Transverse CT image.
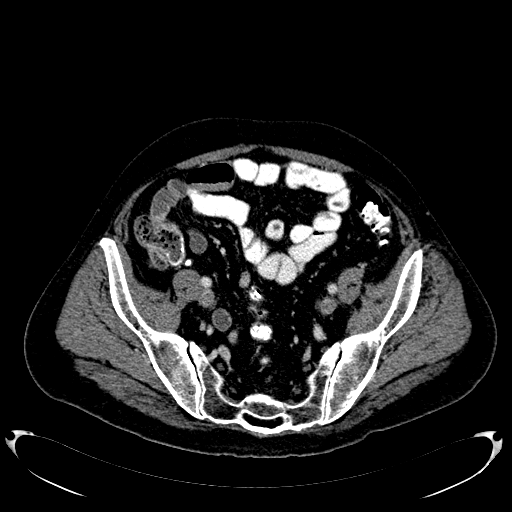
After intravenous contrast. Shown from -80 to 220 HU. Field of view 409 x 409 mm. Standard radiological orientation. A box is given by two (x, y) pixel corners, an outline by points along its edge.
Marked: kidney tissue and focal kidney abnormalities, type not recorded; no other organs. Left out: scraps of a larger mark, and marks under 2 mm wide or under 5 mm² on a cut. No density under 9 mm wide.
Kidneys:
No kidney is on this slice, which lies about 11 cm below the level of the kidneys.